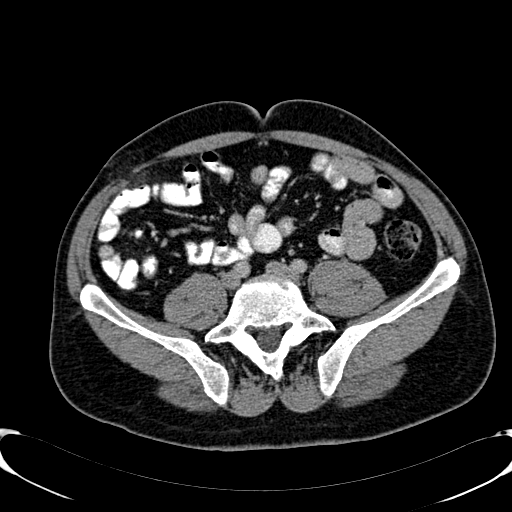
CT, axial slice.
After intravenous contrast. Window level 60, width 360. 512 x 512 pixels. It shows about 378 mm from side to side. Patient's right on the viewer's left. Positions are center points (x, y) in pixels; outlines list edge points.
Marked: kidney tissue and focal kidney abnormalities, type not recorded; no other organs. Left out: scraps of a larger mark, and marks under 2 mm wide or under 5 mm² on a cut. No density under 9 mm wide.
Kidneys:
No kidney is on this slice, which lies about 3 cm below the level of the kidney.